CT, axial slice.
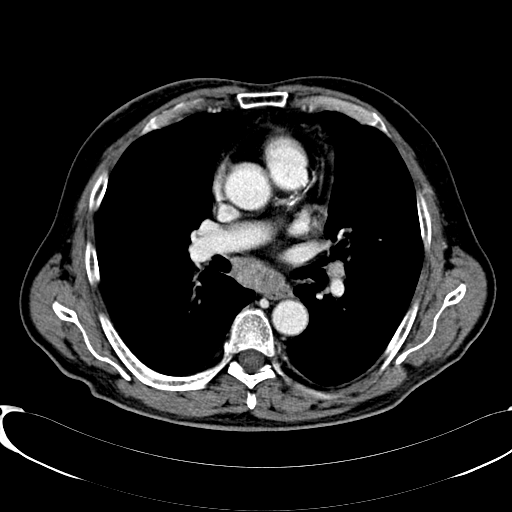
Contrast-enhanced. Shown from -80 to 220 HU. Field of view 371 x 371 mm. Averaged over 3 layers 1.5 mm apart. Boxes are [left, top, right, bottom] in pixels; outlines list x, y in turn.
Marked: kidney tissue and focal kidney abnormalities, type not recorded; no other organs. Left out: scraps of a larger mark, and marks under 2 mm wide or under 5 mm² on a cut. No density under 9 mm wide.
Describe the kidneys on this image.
The slice lies above the level of the kidneys, by about 13 cm; no kidney tissue is cut.